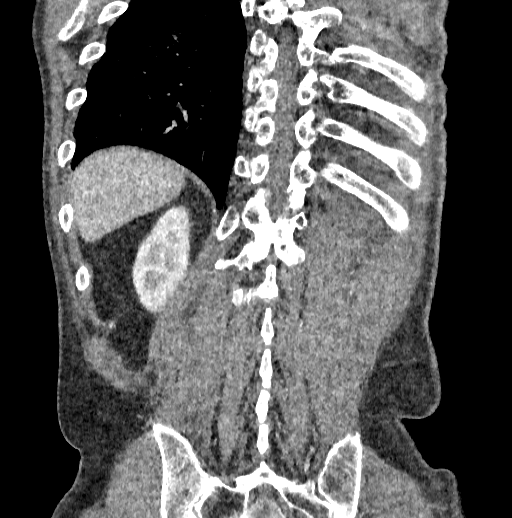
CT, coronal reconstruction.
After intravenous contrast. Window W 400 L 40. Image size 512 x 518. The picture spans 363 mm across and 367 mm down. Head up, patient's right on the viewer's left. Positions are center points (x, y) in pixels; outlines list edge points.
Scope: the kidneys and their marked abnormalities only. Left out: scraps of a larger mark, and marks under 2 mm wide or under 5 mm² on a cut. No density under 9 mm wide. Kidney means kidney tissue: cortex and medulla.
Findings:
Right kidney tissue: outline (173, 208) (183, 208) (188, 213) (188, 267) (178, 288) (165, 301) (164, 304) (158, 310) (147, 310) (142, 302) (140, 293) (135, 284) (134, 264) (137, 258) (138, 250) (142, 242) (154, 228) (159, 218). The left kidney is not seen on this cut.